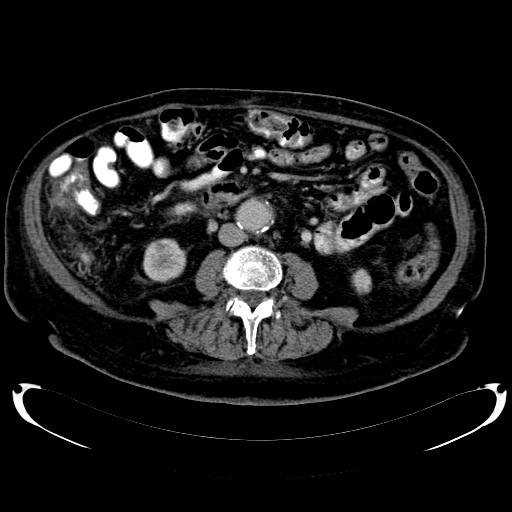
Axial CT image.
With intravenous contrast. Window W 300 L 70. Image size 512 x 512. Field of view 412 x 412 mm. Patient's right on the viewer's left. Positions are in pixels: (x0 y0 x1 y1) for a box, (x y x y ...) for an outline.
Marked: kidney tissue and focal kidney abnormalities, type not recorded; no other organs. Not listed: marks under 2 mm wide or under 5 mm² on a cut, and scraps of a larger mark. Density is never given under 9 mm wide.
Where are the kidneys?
Right kidney tissue: (141 237 187 284), cut through its lower third. Left kidney (350 268 374 295), at the level of its lower third.
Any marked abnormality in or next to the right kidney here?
Yes. The right kidney has a lesion of 6 mm, anterior part, at (156 242 165 250).
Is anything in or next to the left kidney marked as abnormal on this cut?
No. No lesion is recorded in the left kidney on this cut.